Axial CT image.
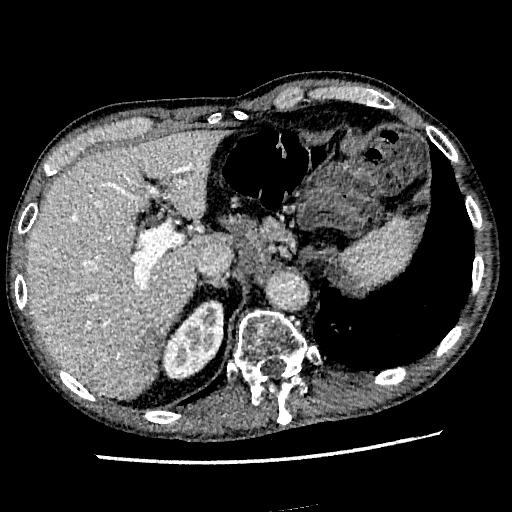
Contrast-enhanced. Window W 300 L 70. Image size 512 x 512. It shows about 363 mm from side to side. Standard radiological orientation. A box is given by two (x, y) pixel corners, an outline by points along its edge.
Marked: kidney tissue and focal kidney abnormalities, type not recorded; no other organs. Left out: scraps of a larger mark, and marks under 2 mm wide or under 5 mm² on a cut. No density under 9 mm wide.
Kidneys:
Right kidney (162, 300)-(226, 380); the slice crosses its upper third. No left kidney on this image.
No focal abnormality is marked in the right kidney on this image.